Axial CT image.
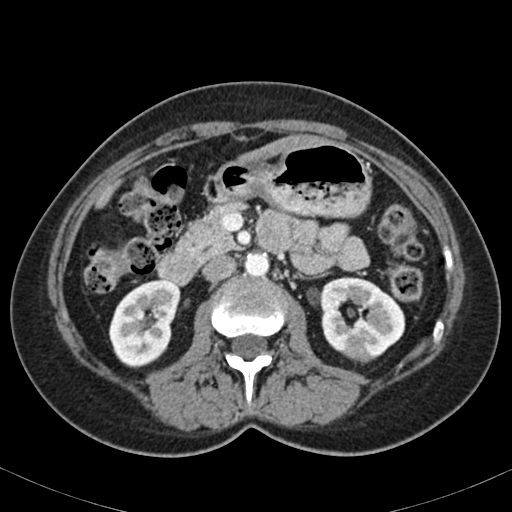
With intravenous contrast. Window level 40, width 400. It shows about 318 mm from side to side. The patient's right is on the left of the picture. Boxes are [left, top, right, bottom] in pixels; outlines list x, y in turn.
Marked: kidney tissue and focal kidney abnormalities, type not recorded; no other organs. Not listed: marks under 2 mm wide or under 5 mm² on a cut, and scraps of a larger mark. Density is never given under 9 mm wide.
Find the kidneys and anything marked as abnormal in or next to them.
The right renal parenchyma is at [108, 278, 183, 369]. Left kidney tissue: outline [344, 277, 364, 279, 380, 287, 398, 303, 401, 312, 403, 312, 405, 316, 404, 333, 398, 340, 389, 346, 381, 355, 376, 358, 371, 359, 368, 350, 364, 345, 355, 343, 348, 339, 346, 340, 344, 343, 344, 353, 334, 348, 330, 344, 325, 335, 323, 328, 324, 313, 322, 306, 323, 289, 331, 281].
Abnormality of the left kidney, posterior part, 20 x 12 mm, outline [347, 339, 356, 343, 365, 345, 368, 349, 371, 360, 368, 362, 361, 362, 345, 355, 344, 342]; about 90 HU inside, hypodense to the adjacent parenchyma (130 HU).
No focal abnormality is marked in the right kidney on this image.